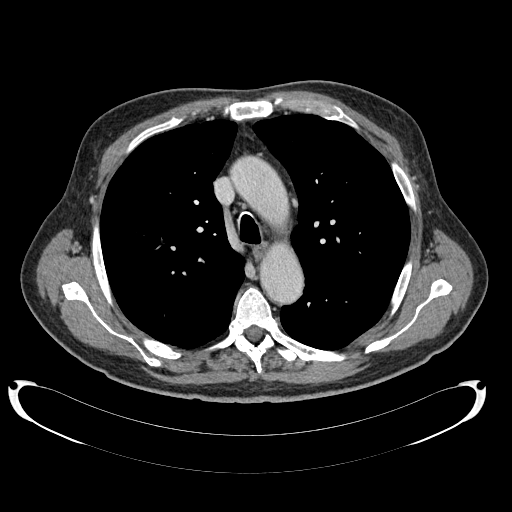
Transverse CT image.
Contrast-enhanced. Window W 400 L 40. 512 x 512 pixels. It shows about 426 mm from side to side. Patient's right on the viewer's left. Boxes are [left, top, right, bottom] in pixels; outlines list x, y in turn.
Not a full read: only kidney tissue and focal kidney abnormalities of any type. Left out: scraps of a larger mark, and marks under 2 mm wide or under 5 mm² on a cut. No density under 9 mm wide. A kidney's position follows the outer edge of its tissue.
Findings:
This slice is about 18 cm above the level of the kidneys and shows no kidney.